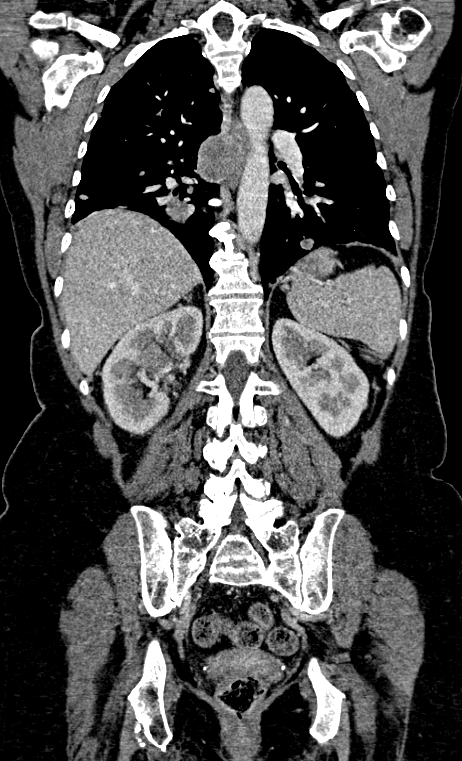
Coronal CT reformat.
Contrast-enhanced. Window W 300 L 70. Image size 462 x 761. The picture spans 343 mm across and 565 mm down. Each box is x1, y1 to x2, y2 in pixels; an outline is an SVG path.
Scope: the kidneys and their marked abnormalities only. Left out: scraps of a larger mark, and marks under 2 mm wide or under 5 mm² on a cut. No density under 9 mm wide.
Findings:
Right kidney tissue: x1=100 y1=304 x2=205 y2=437. The left renal parenchyma is at x1=270 y1=316 x2=372 y2=440.
The right kidney has a focal lesion of 23 x 20 mm, middle third, outline M151 337L155 338L156 345L160 349V353L156 357H154L149 363H141L136 356V352L129 345L133 343L146 342Z; about 70 HU inside, similar to the adjacent parenchyma (75 HU).
No focal abnormality is marked in the left kidney on this image.